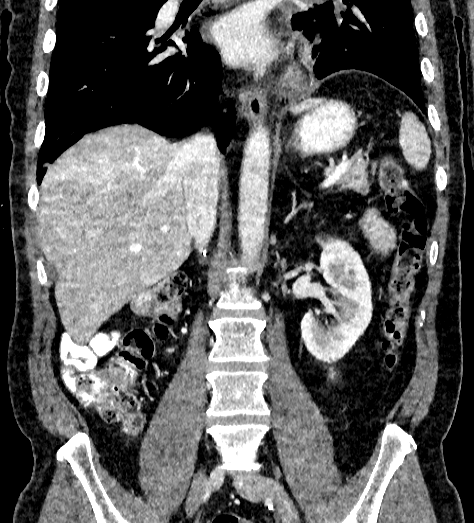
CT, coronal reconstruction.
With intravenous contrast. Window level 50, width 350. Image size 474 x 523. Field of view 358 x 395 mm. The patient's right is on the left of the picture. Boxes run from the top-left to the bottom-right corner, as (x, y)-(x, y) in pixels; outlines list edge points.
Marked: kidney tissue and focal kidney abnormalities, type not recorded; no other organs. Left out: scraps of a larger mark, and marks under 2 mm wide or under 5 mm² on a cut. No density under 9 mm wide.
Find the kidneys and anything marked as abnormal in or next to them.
No right kidney on this image. Left kidney tissue: outline (330, 238) (336, 238) (347, 242) (359, 255) (369, 278) (370, 295) (372, 297) (372, 316) (370, 318) (368, 326) (348, 353) (343, 358) (333, 363) (325, 363) (323, 361) (317, 360) (305, 347) (302, 338) (301, 322) (305, 314) (311, 312) (319, 319) (320, 323) (323, 325) (326, 323) (329, 326) (330, 326) (336, 323) (335, 318) (339, 311) (339, 309) (337, 307) (332, 306) (331, 304) (331, 301) (335, 298) (332, 295) (332, 288) (325, 279) (320, 268) (322, 244) (325, 240).
No lesion is recorded in the left kidney on this cut.